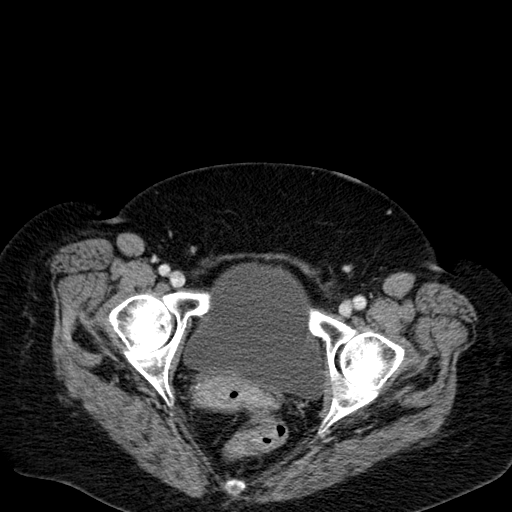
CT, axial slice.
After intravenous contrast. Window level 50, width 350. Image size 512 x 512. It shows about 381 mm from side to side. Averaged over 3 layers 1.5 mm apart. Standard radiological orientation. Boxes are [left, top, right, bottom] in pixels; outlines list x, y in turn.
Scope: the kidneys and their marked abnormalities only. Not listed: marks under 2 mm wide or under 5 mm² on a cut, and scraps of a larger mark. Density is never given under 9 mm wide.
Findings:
The slice lies below the level of the kidneys, by roughly 15 cm; no kidney tissue is cut.